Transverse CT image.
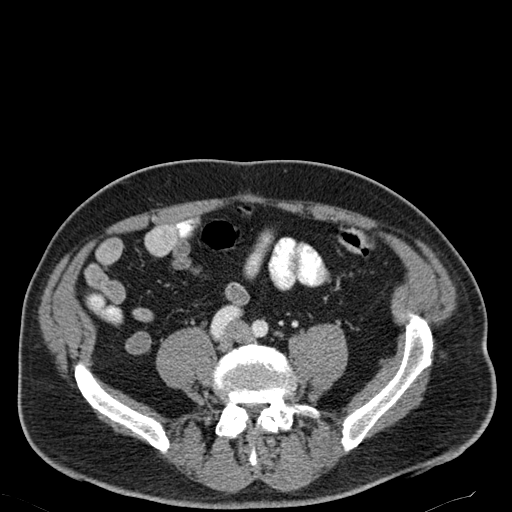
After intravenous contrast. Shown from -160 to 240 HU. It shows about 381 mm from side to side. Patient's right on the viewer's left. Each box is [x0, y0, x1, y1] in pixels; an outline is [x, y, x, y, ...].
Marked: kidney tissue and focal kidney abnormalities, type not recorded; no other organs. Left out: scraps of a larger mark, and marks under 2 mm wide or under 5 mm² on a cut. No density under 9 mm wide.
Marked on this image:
This slice is about 6 cm below the level of the kidneys and shows no kidney.